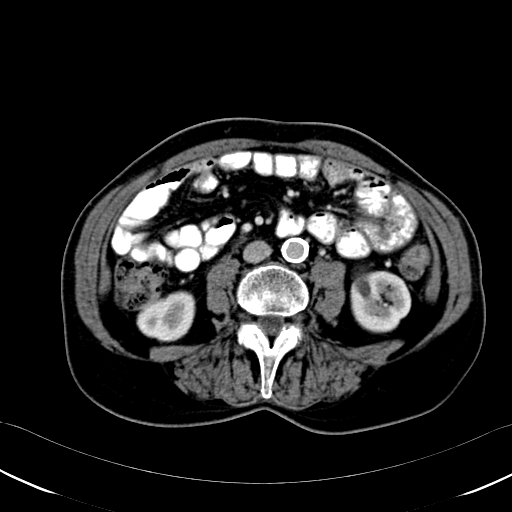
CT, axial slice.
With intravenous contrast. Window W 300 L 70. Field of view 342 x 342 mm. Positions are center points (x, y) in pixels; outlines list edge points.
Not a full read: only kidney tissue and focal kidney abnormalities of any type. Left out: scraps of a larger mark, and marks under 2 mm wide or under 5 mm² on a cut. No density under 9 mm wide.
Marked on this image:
Right kidney tissue: outline (180, 290) (186, 290) (187, 292) (192, 293) (193, 297) (195, 298) (195, 317) (193, 318) (192, 326) (190, 327) (189, 331) (183, 337) (172, 341) (163, 341) (155, 337) (147, 337) (141, 331) (138, 325) (138, 317) (142, 308) (145, 305) (149, 304) (150, 302) (155, 301) (156, 299) (164, 298) (165, 296) (170, 295) (174, 292) (179, 292), at the level of its lower pole. Left kidney tissue: outline (374, 271) (391, 272) (392, 274) (400, 277) (406, 283) (412, 299) (409, 313) (406, 317) (404, 317) (401, 320) (397, 328) (393, 329) (392, 331) (370, 331) (369, 329) (365, 329) (363, 326) (359, 325) (358, 321) (353, 316) (352, 302) (350, 301) (350, 289) (352, 288) (352, 283) (356, 284) (360, 294) (367, 299) (371, 294) (371, 290) (366, 274) (368, 272); the slice crosses its lower pole.
24 x 14 mm abnormality of the left kidney, anteromedial part, at center (360, 281); attenuation near 5 HU, darker than the nearby kidney tissue (about 120 HU).
No abnormality is recorded in the right kidney on this cut.